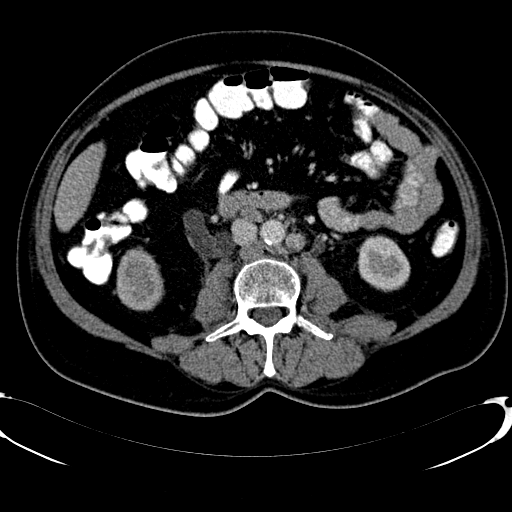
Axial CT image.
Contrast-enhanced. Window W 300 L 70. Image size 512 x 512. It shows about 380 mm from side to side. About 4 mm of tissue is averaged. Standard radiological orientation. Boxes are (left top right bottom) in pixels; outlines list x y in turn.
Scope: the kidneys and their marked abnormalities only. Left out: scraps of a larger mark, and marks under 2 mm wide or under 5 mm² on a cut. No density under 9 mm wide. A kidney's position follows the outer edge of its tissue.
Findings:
Right kidney (115 247 165 312), cut through its lower pole. The left renal parenchyma is at (356 234 413 293); the slice crosses its lower pole.
No focal abnormality is marked in either kidney on this image.